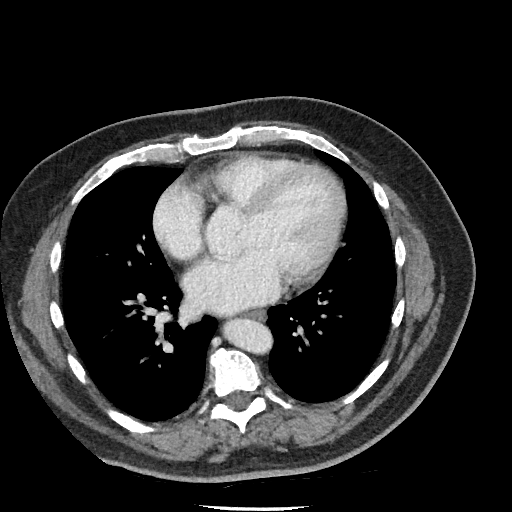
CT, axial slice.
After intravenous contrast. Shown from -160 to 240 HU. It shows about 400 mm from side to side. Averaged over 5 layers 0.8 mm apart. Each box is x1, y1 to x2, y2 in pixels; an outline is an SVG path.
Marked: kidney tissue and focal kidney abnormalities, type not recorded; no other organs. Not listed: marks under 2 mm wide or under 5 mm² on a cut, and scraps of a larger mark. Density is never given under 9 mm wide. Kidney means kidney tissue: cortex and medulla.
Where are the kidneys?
No kidney is on this slice, which lies about 8 cm above the level of the kidney.
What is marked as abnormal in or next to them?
None.